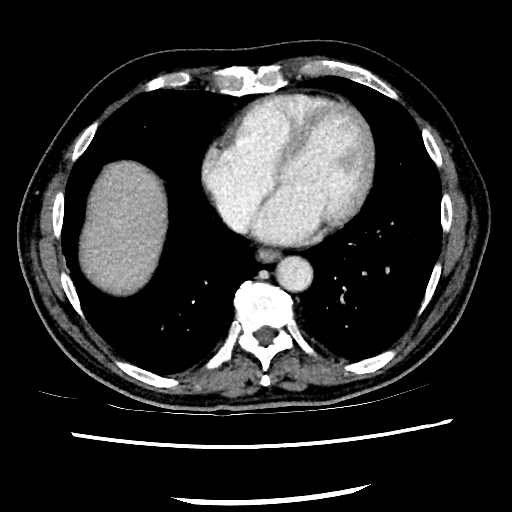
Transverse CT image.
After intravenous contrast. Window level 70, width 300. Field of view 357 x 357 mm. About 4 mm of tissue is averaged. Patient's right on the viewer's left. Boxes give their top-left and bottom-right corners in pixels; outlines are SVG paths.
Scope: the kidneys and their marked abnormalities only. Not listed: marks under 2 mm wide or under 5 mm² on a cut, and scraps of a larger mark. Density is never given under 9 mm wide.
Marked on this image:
The slice lies above the level of the kidneys, by about 7 cm; no kidney tissue is cut.